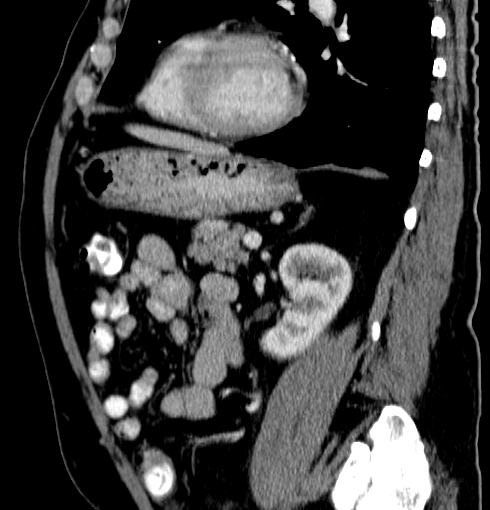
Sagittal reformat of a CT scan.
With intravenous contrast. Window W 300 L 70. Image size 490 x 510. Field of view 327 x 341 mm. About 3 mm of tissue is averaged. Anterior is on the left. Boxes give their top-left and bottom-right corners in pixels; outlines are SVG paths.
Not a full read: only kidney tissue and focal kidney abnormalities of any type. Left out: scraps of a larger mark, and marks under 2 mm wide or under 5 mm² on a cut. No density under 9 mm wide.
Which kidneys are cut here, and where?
Left kidney x1=259 y1=241 x2=353 y2=362.
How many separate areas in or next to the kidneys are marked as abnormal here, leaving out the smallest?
None to list on this cut.